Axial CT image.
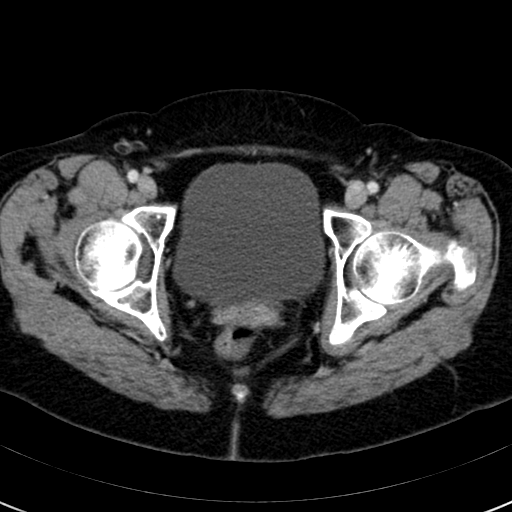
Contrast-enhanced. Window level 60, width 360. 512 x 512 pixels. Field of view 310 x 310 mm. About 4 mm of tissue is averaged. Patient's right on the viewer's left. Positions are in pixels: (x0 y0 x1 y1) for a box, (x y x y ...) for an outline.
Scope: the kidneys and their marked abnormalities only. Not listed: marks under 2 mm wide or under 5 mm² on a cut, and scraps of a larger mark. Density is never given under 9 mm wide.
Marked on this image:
This slice is about 20 cm below the level of the kidneys and shows no kidney.